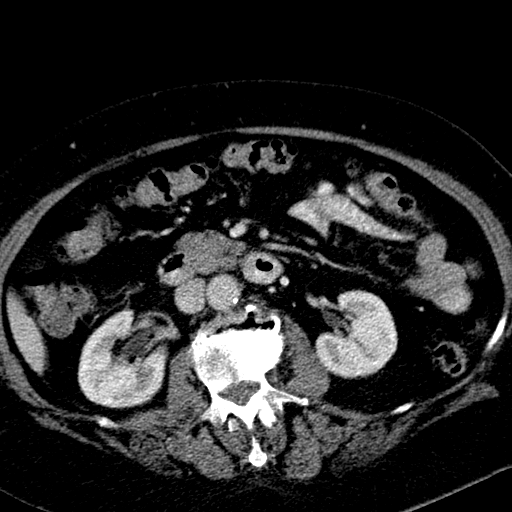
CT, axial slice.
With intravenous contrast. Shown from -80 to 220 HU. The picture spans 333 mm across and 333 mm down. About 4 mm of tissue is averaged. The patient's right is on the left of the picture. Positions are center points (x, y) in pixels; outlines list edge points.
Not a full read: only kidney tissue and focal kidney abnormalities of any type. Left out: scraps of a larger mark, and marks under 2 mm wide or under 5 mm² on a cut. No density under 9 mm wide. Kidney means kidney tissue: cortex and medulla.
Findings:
Right kidney tissue: outline (123, 311) (131, 311) (134, 314) (134, 320) (132, 321) (131, 329) (129, 330) (128, 334) (125, 337) (118, 338) (112, 345) (112, 363) (117, 364) (122, 363) (125, 361) (129, 366) (136, 366) (137, 364) (142, 363) (146, 358) (150, 357) (160, 347) (165, 347) (166, 349) (166, 361) (160, 387) (158, 388) (158, 391) (148, 401) (132, 407) (111, 408) (103, 406) (102, 404) (94, 403) (86, 397) (85, 393) (81, 391) (80, 382) (78, 381) (78, 369) (80, 368) (80, 358) (81, 352) (83, 351) (83, 346) (85, 345) (89, 337) (106, 320) (113, 317) (118, 312); the slice crosses its middle third. Left kidney tissue: outline (349, 291) (369, 292) (370, 294) (377, 295) (379, 298) (381, 298) (383, 302) (386, 304) (389, 311) (391, 312) (392, 319) (395, 323) (395, 330) (397, 331) (397, 349) (395, 350) (395, 354) (392, 356) (391, 360) (388, 361) (381, 368) (380, 371) (376, 372) (375, 374) (365, 375) (364, 377) (341, 377) (340, 375) (332, 374) (330, 371) (327, 371) (326, 367) (321, 363) (320, 358) (317, 354) (317, 340) (321, 334) (334, 334) (342, 338) (348, 338) (351, 336) (352, 331) (354, 330) (354, 328) (352, 327) (352, 323) (355, 319) (354, 315) (347, 314) (340, 308) (340, 305) (338, 304) (338, 295) (342, 294) (343, 292); the slice crosses its middle third.
No lesion is recorded in either kidney on this cut.